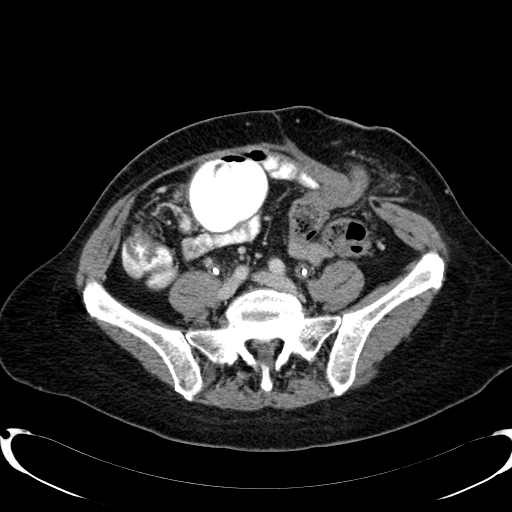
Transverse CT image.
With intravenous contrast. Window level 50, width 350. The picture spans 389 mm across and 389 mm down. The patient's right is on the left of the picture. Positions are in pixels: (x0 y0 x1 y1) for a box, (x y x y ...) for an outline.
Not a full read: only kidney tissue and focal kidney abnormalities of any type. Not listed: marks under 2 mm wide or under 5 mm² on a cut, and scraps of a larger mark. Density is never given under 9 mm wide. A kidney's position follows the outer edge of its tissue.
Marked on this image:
The slice lies below the level of the kidneys, by roughly 6 cm; no kidney tissue is cut.